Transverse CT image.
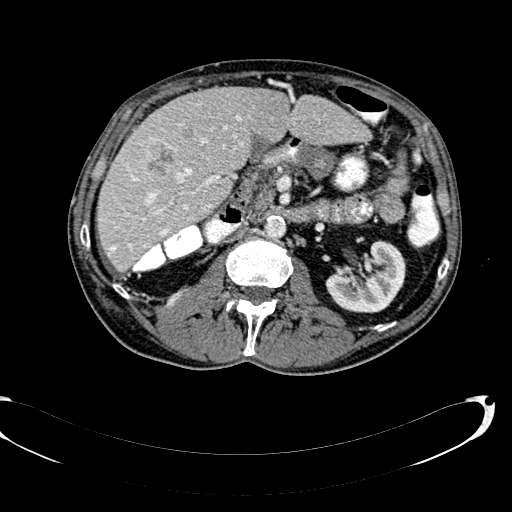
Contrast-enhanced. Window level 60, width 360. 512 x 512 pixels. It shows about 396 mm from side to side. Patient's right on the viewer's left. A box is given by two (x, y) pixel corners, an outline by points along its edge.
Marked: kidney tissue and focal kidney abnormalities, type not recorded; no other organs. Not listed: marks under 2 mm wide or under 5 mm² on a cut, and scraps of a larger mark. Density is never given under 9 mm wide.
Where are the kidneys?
The right renal fossa holds no kidney. The left renal parenchyma is at (324, 238)-(408, 315); the slice crosses its mid portion.
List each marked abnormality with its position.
No focal abnormality is marked in the left kidney on this image.